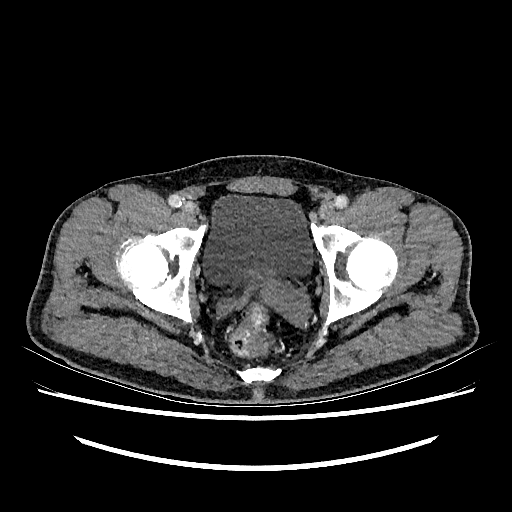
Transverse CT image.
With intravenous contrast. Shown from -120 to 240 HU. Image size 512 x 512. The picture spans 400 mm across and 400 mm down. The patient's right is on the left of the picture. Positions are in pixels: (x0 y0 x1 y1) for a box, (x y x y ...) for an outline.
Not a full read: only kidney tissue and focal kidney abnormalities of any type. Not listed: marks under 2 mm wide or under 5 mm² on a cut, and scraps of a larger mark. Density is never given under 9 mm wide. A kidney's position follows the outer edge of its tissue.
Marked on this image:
This slice is roughly 16 cm below the level of the kidneys and shows no kidney.